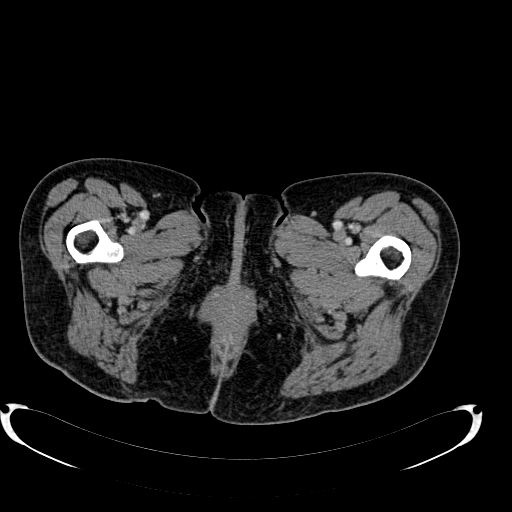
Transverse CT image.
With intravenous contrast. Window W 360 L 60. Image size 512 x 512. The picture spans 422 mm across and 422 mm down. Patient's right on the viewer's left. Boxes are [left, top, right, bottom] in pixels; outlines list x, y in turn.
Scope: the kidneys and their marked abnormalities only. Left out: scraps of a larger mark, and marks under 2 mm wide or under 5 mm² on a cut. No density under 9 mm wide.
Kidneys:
This slice is roughly 25 cm below the level of the kidneys and shows no kidney.